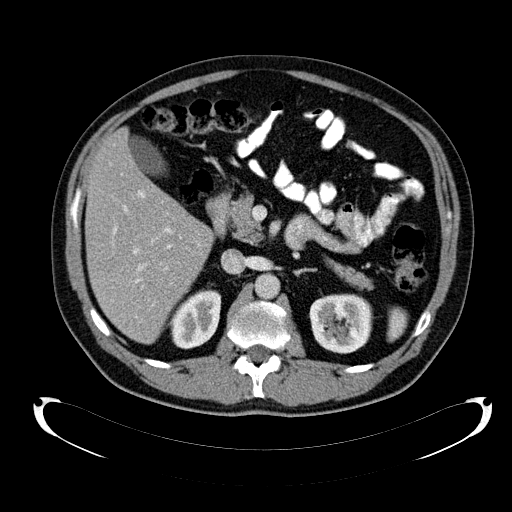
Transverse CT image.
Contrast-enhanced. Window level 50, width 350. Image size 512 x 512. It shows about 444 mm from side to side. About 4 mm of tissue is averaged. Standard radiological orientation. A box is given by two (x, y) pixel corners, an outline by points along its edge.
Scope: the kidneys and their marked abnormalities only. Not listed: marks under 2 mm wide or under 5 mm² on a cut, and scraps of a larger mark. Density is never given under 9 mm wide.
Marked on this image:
The right renal parenchyma is at (169, 288)-(223, 351), cut through its upper pole. The left renal parenchyma is at (308, 293)-(373, 355); the slice crosses its upper pole.
No focal abnormality is marked in either kidney on this image.